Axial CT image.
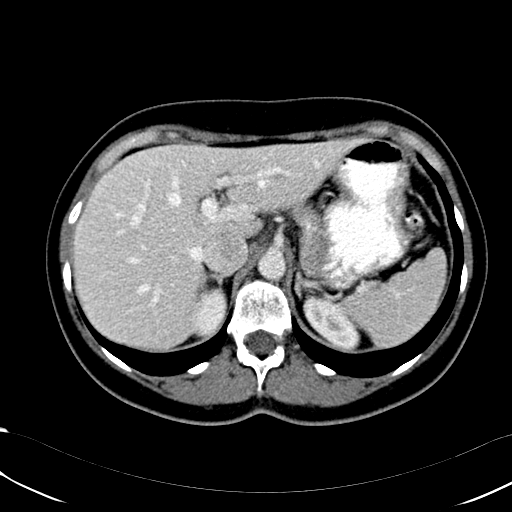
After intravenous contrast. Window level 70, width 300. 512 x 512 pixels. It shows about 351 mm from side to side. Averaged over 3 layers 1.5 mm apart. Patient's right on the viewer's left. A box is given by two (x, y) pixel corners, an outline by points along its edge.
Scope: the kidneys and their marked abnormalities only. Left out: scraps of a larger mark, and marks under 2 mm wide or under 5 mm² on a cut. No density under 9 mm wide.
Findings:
Right kidney tissue: outline (215, 289) (220, 290) (225, 295) (226, 298) (226, 310) (224, 317) (218, 327) (213, 332) (208, 334) (199, 333) (196, 331) (194, 326) (194, 318) (196, 315) (198, 304) (201, 298) (206, 293); the slice crosses its upper third. Left kidney tissue: outline (310, 297) (319, 297) (329, 300) (335, 303) (340, 308) (342, 313) (354, 325) (355, 329) (360, 335) (360, 341) (355, 347) (342, 348) (335, 346) (322, 338) (315, 330) (311, 328) (306, 321) (304, 313) (304, 303); the slice crosses its upper third.
No focal lesion is recorded in either kidney on this cut.